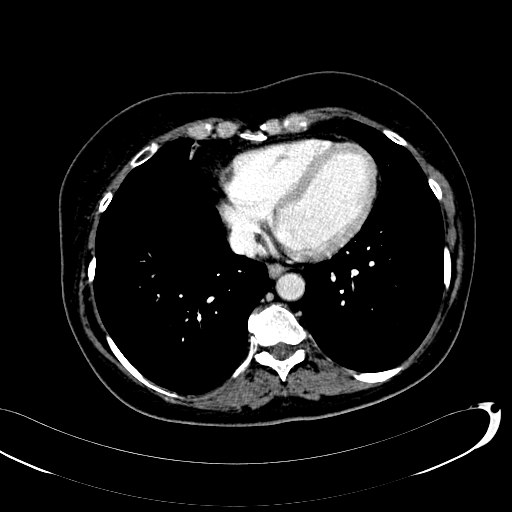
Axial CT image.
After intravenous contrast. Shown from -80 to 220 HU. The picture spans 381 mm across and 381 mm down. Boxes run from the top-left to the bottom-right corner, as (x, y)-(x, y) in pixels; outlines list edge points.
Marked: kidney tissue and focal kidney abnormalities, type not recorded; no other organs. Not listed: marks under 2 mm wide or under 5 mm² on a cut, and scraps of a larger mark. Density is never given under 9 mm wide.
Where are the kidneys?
The slice lies above the level of the kidneys, by about 9 cm; no kidney tissue is cut.
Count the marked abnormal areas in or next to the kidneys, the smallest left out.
None.